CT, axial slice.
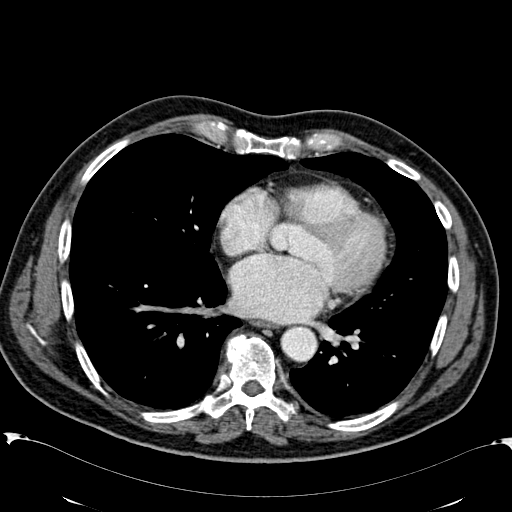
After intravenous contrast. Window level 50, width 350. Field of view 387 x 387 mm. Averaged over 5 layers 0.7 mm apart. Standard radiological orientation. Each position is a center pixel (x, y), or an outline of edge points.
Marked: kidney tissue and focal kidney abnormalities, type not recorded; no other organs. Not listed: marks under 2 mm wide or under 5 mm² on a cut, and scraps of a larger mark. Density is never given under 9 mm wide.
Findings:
The slice lies above the level of the kidneys, by about 9 cm; no kidney tissue is cut.